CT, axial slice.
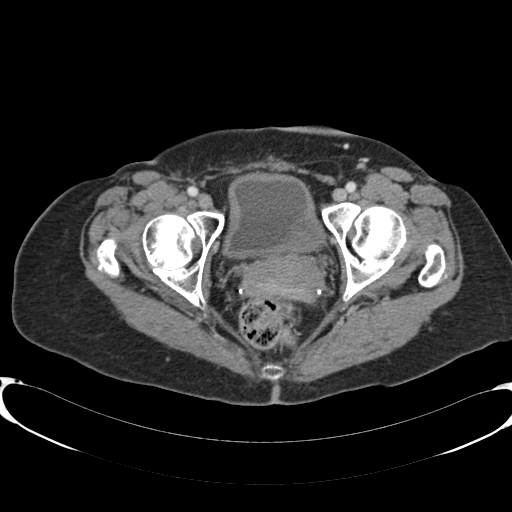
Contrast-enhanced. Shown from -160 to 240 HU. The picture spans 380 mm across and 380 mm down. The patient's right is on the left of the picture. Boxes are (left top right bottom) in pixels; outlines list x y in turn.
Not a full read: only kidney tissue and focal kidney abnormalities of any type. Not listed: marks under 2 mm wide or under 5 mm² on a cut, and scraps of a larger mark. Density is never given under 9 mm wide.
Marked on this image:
No kidney is on this slice, which lies roughly 15 cm below the level of the kidneys.